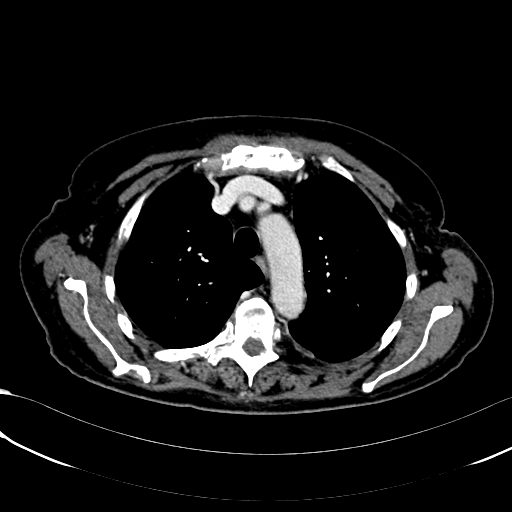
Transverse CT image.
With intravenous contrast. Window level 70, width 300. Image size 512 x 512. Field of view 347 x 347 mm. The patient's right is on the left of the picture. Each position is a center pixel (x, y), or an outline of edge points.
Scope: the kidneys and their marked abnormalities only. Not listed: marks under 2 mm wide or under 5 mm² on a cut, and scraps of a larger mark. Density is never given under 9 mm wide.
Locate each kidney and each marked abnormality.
This slice is roughly 16 cm above the level of the kidneys and shows no kidney.